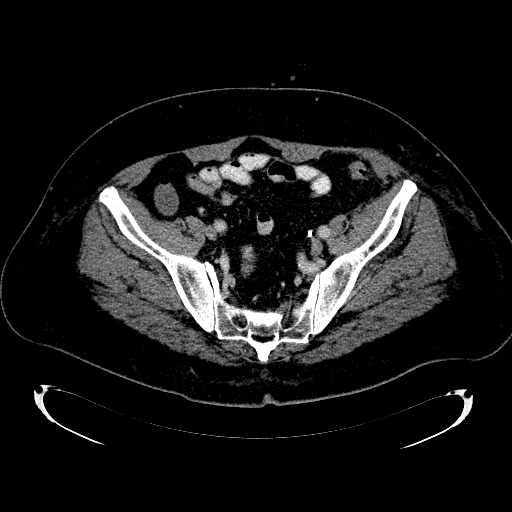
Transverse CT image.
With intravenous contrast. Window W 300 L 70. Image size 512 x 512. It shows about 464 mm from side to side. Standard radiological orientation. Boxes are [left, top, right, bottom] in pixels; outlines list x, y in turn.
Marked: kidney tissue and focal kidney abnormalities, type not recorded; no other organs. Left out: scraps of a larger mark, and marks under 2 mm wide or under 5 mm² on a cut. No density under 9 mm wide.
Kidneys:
No kidney is on this slice, which lies roughly 12 cm below the level of the kidneys.